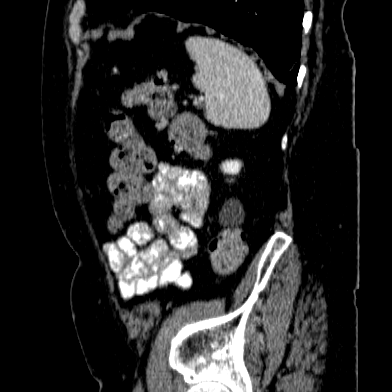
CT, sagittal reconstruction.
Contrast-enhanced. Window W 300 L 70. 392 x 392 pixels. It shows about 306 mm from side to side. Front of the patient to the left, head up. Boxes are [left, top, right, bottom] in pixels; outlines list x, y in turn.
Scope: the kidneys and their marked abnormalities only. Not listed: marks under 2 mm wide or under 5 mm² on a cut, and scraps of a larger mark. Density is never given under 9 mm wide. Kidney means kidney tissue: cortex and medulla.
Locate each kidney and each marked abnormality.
Left kidney [218, 157, 244, 179].
22 mm focal abnormality of the left kidney, lower pole, at [220, 199, 246, 228]; about 5 HU inside, near water density.